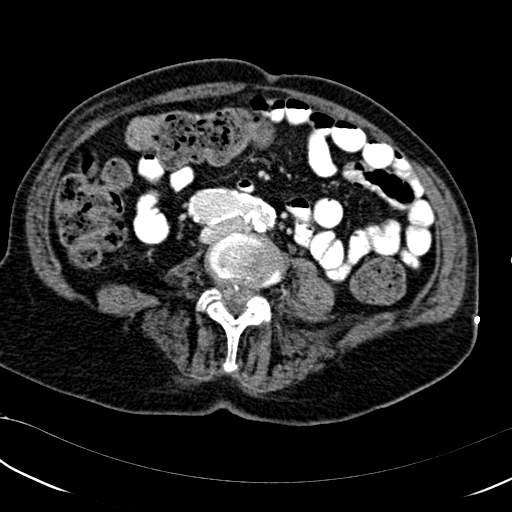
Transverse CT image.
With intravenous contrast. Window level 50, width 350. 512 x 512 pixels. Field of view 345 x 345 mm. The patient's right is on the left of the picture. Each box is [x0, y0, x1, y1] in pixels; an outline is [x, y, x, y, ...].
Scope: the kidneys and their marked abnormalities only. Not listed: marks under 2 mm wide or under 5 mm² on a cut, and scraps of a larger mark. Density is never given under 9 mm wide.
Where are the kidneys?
This slice is roughly 3 cm below the level of the kidney and shows no kidney.
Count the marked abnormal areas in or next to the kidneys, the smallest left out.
None.